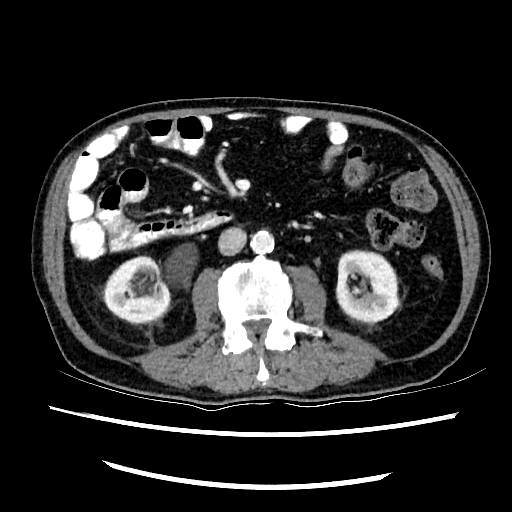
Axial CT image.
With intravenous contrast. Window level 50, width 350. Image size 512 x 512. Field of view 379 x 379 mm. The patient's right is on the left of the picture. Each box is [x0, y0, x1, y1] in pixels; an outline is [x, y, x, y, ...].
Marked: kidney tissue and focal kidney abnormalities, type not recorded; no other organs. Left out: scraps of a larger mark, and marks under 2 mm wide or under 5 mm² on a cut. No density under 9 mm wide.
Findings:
Right kidney tissue: outline [138, 257, 149, 257, 158, 266, 159, 271, 146, 270, 136, 274, 135, 280, 131, 281, 132, 296, 135, 299, 136, 297, 153, 297, 153, 296, 150, 296, 153, 294, 155, 282, 160, 280, 166, 285, 169, 292, 168, 309, 158, 320, 155, 320, 154, 322, 150, 323, 132, 323, 129, 320, 123, 319, 122, 317, 115, 315, 105, 303, 105, 289, 107, 288, 108, 281, 111, 279, 113, 274, 124, 263]; the slice crosses its lower pole. Left kidney tissue: outline [350, 251, 369, 251, 370, 253, 381, 255, 389, 263, 394, 273, 396, 274, 397, 296, 399, 297, 399, 307, 394, 310, 392, 315, 390, 315, 384, 320, 381, 320, 380, 322, 361, 322, 360, 320, 354, 319, 353, 317, 347, 315, 340, 307, 338, 298, 336, 297, 336, 285, 338, 284, 339, 275, 339, 259, 342, 257, 343, 254, 349, 253]; the slice crosses its lower pole.
No focal abnormality is marked in either kidney on this image.